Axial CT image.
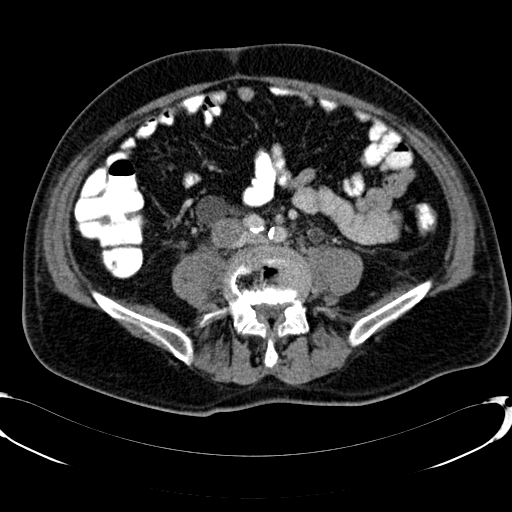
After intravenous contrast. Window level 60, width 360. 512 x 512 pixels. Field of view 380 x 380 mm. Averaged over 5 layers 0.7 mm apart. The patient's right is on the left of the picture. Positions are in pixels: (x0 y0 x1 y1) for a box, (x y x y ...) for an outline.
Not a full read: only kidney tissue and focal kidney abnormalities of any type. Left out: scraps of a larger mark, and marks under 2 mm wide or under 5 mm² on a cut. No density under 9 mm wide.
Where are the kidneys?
The slice lies below the level of the kidneys, by roughly 3 cm; no kidney tissue is cut.
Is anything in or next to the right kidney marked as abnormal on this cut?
No.
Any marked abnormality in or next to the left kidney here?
No.